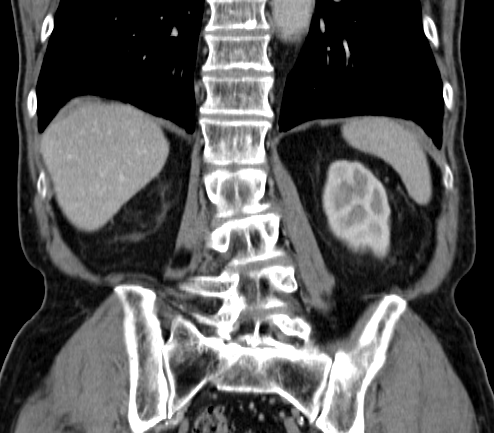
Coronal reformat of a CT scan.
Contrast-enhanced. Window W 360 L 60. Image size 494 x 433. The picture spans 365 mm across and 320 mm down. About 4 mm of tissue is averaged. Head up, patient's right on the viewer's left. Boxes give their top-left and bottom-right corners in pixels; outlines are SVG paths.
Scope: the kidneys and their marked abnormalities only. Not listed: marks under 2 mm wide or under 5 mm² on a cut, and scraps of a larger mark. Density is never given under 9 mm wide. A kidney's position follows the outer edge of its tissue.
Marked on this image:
The right kidney is not seen on this cut. Left kidney tissue: x1=321 y1=157 x2=393 y2=260.
The left kidney shows no marked focal abnormality here.